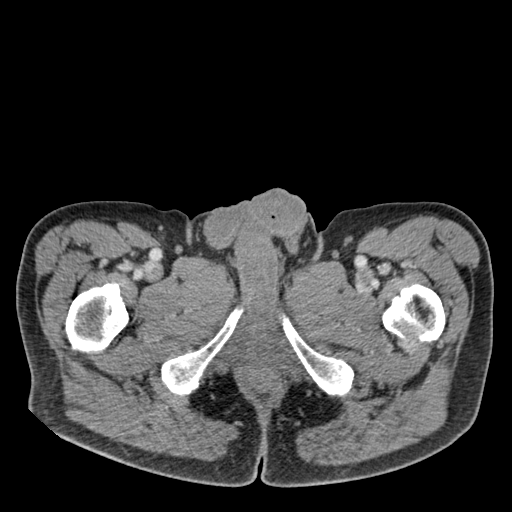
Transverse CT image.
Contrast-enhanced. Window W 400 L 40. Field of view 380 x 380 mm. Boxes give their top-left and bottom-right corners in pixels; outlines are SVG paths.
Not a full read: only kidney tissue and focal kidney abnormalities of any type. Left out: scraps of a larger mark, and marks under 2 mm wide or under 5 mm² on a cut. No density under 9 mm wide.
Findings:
This slice is about 22 cm below the level of the kidney and shows no kidney.